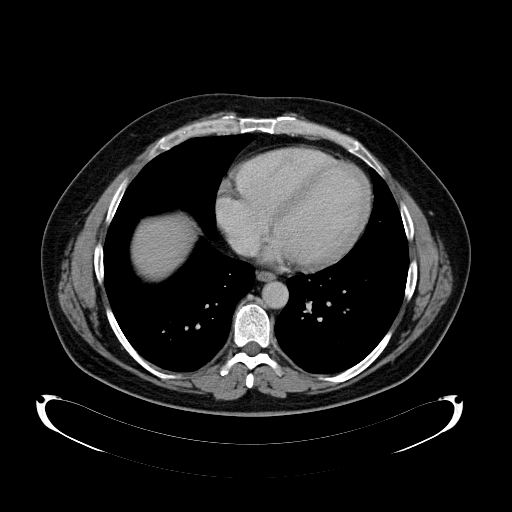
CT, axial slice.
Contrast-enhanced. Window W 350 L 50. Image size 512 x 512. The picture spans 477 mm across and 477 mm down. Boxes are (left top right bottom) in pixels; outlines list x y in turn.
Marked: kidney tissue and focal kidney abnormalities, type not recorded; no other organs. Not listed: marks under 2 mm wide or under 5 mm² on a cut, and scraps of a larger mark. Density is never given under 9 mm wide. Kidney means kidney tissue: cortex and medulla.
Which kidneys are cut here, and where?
This slice is about 10 cm above the level of the kidneys and shows no kidney.
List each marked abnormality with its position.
None.